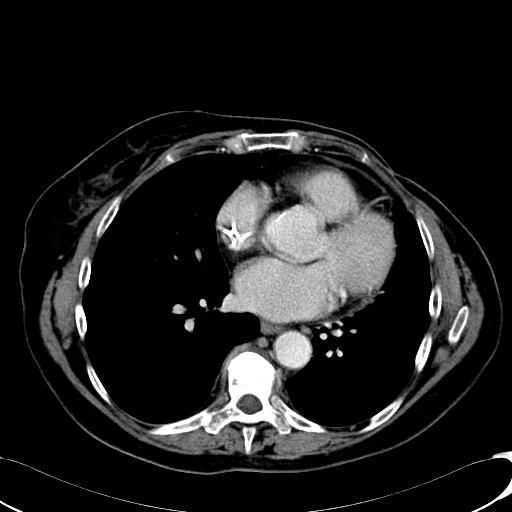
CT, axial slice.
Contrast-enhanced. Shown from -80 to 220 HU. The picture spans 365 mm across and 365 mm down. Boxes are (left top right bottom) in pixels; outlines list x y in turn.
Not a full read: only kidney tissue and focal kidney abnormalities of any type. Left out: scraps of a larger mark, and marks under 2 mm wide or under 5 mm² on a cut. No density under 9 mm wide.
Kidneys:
The slice lies above the level of the kidneys, by about 8 cm; no kidney tissue is cut.